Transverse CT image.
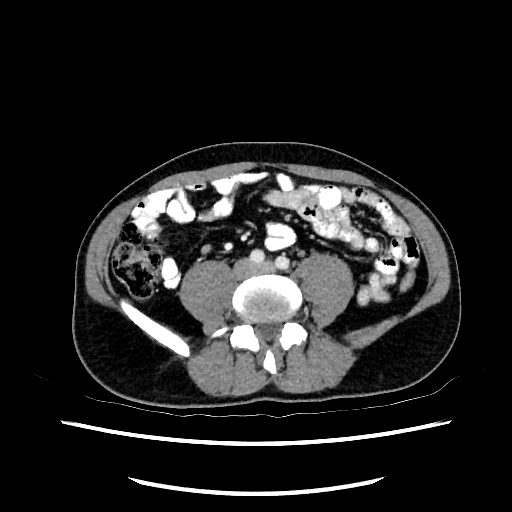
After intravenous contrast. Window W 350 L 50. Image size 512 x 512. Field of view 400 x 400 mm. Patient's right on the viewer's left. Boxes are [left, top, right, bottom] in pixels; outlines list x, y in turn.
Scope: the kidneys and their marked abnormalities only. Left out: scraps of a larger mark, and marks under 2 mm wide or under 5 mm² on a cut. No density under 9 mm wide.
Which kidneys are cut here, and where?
The slice lies below the level of the kidneys, by about 4 cm; no kidney tissue is cut.
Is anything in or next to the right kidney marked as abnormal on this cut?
No.
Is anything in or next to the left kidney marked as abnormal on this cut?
No.